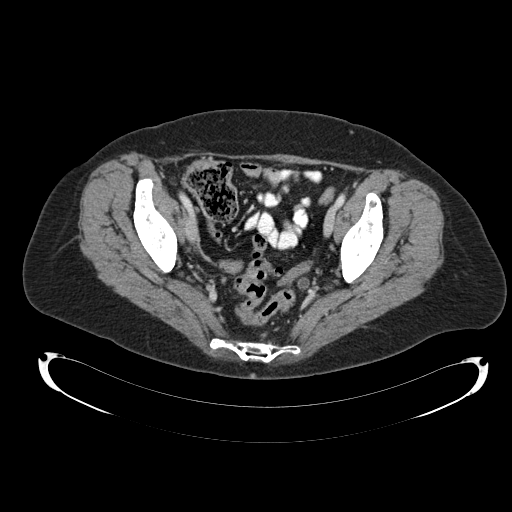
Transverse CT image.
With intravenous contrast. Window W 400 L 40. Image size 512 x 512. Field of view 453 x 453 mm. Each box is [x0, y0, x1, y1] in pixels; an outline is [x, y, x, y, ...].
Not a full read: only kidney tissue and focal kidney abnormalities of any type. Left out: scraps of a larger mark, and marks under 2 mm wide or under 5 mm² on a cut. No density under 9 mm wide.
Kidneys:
The slice lies below the level of the kidneys, by roughly 11 cm; no kidney tissue is cut.